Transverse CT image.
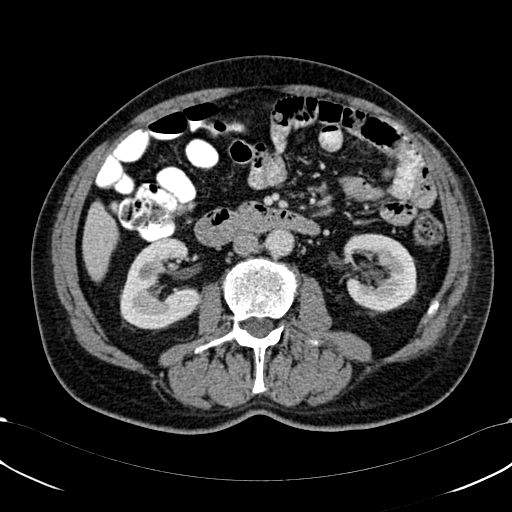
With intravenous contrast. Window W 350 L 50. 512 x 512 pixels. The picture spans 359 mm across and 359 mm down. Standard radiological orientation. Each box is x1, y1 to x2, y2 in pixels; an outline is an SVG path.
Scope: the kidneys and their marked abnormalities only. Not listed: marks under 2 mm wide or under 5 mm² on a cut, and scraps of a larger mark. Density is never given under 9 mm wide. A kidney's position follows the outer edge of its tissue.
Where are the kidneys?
Right kidney x1=119 y1=238 x2=203 y2=331, cut through its mid portion. Left kidney tissue: x1=342 y1=232 x2=418 y2=314; the slice crosses its mid portion.
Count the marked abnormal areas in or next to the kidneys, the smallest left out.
One.
Focal abnormality of the right kidney, at x1=138 y1=265 x2=151 y2=279; only its edge is cut here.
The left kidney shows no marked focal abnormality here.